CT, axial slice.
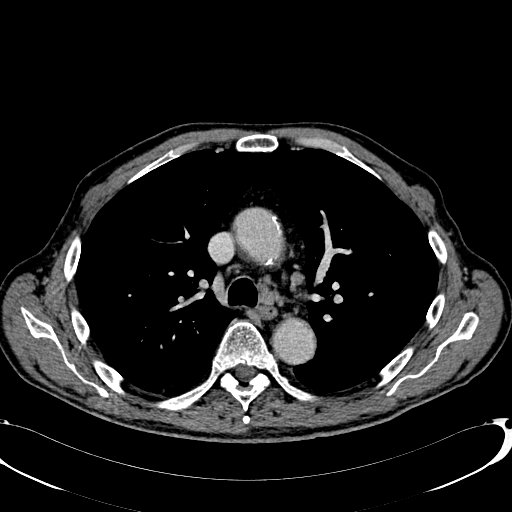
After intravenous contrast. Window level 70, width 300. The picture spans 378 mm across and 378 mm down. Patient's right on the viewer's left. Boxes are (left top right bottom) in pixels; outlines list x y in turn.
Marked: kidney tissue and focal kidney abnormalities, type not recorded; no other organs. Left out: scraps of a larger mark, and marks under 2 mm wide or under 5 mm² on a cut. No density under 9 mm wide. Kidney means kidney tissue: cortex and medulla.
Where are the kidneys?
The slice lies above the level of the kidneys, by roughly 20 cm; no kidney tissue is cut.
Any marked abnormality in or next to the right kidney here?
No.
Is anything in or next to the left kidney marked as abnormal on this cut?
No.